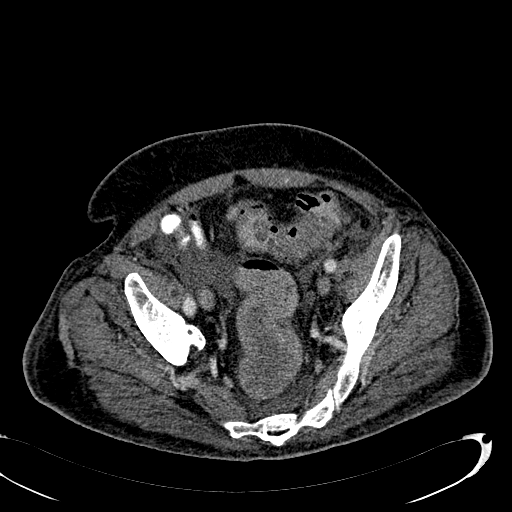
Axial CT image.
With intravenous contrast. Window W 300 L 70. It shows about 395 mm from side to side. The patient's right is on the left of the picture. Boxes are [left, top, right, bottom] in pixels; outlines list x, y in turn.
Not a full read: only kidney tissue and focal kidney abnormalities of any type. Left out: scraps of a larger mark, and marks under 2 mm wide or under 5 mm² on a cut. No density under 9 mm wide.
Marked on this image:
No kidney is on this slice, which lies roughly 7 cm below the level of the kidneys.